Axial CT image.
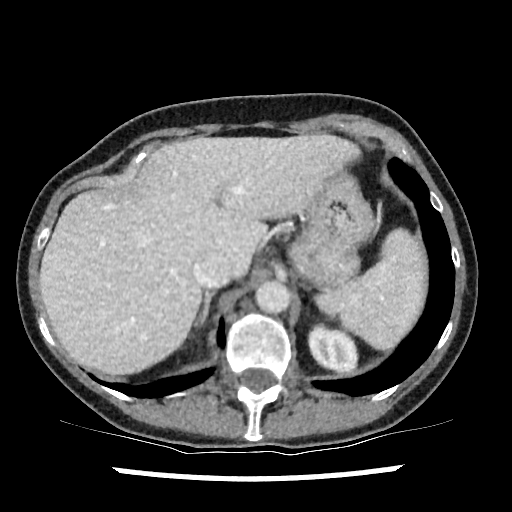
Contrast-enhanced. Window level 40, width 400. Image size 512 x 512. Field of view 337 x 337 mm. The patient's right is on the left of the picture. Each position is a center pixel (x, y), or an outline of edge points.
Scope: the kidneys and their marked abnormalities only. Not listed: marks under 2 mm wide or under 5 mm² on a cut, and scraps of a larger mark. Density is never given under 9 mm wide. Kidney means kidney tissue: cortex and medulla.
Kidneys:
No right kidney on this image. Left kidney tissue: outline (316, 325) (324, 325) (329, 330) (345, 331) (351, 336) (351, 338) (356, 343) (357, 351) (359, 352) (359, 363) (357, 364) (357, 368) (354, 371) (333, 371) (332, 369) (324, 368) (314, 360) (314, 358) (311, 356) (310, 344) (308, 343) (308, 339) (310, 338) (311, 330), cut through its upper third.
No focal abnormality is recorded in the left kidney on this cut.